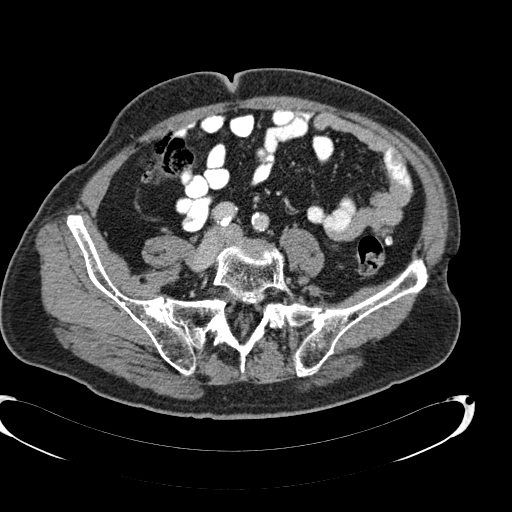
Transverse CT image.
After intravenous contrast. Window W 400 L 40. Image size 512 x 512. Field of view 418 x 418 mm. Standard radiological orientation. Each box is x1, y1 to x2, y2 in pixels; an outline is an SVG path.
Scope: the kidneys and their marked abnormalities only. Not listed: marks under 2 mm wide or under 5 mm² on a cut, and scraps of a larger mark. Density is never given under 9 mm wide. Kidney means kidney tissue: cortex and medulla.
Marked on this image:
The slice lies below the level of the kidneys, by about 5 cm; no kidney tissue is cut.